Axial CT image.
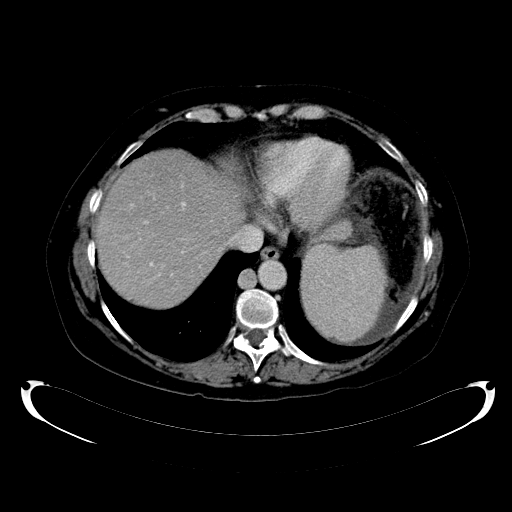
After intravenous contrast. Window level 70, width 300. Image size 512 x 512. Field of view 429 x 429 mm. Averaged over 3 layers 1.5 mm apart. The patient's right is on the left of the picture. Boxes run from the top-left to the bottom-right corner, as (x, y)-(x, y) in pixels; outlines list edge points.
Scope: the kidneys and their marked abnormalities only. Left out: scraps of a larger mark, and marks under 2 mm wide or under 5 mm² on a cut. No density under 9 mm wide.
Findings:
This slice is about 5 cm above the level of the kidney and shows no kidney.